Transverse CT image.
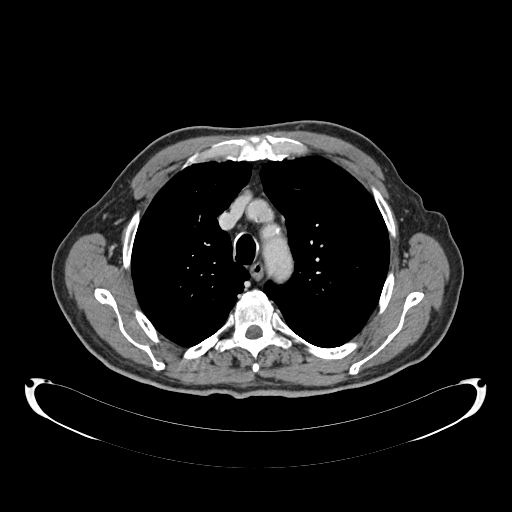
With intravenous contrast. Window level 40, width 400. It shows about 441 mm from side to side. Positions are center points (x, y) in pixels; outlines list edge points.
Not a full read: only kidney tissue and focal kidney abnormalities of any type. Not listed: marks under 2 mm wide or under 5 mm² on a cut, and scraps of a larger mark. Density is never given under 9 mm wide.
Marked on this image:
The slice lies above the level of the kidneys, by about 20 cm; no kidney tissue is cut.